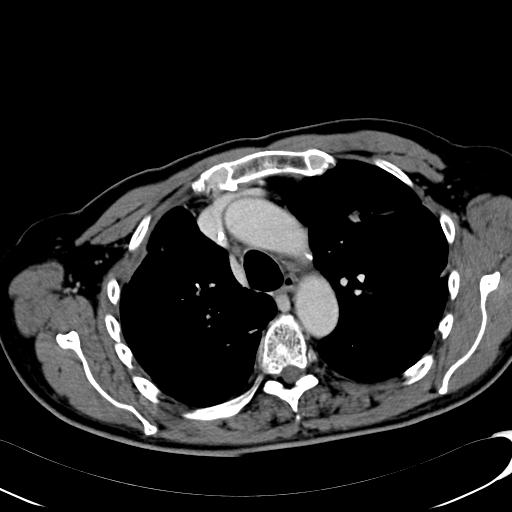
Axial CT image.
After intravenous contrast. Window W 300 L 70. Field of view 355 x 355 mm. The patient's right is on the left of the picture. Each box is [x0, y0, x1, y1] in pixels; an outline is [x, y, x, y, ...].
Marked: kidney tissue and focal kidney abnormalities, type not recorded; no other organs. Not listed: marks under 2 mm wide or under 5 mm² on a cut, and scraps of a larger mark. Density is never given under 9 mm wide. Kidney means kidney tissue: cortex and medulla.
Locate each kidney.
This slice is roughly 18 cm above the level of the kidneys and shows no kidney.
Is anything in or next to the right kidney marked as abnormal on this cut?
No.
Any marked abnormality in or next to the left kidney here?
No.